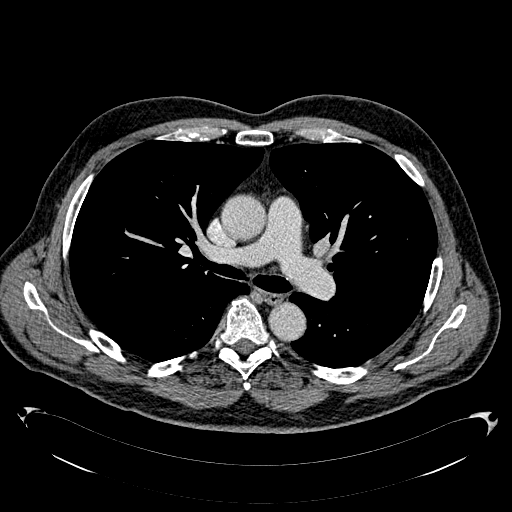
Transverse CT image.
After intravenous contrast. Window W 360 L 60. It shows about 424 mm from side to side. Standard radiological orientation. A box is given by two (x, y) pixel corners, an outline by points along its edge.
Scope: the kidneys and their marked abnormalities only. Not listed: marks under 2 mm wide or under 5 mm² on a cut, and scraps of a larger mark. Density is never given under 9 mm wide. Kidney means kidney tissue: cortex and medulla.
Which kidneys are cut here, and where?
This slice is about 16 cm above the level of the kidney and shows no kidney.
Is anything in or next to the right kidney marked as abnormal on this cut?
No.
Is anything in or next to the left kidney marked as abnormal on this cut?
No.